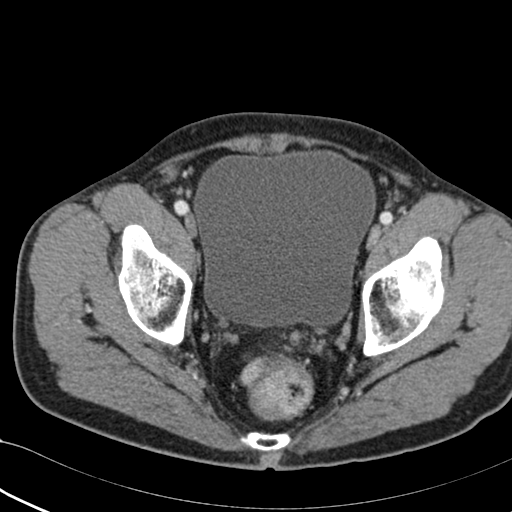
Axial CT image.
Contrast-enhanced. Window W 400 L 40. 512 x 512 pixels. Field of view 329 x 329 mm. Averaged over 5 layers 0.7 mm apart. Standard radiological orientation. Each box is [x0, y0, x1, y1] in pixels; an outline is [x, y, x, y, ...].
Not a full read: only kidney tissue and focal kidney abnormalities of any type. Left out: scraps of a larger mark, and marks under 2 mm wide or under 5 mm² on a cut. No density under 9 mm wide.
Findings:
This slice is roughly 15 cm below the level of the kidney and shows no kidney.